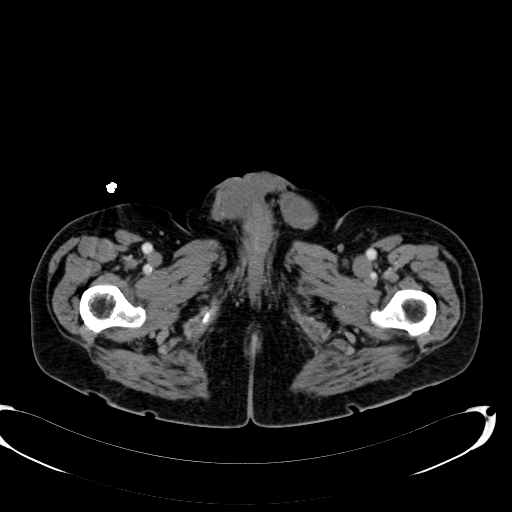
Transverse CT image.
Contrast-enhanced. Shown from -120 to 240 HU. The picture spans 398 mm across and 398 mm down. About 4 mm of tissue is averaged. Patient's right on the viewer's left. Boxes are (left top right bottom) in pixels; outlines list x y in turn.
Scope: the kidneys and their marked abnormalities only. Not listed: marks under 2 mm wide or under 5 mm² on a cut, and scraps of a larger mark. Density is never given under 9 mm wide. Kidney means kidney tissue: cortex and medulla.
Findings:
No kidney is on this slice, which lies about 26 cm below the level of the kidneys.